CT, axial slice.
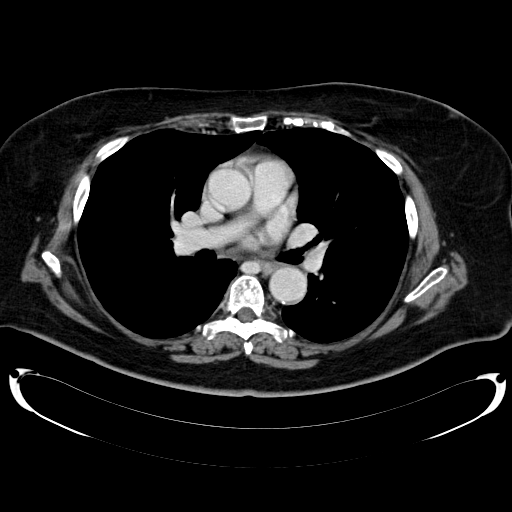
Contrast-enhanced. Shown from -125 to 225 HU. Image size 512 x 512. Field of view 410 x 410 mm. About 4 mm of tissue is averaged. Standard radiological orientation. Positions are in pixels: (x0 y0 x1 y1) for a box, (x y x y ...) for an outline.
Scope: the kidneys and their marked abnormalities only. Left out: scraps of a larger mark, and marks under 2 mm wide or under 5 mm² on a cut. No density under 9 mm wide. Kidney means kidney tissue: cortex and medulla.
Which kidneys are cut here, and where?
The slice lies above the level of the kidney, by about 19 cm; no kidney tissue is cut.
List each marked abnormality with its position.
None.